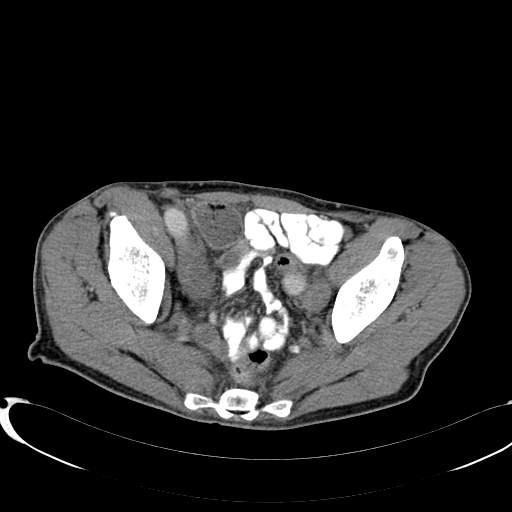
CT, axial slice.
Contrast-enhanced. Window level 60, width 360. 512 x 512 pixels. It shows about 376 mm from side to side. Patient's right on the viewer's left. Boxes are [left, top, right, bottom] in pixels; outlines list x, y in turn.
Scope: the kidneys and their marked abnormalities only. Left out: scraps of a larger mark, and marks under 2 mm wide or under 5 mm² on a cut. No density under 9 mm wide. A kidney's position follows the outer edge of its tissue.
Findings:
No kidney is on this slice, which lies roughly 14 cm below the level of the kidneys.